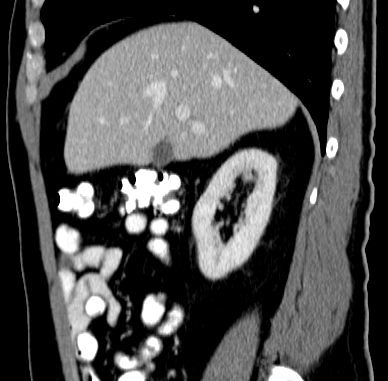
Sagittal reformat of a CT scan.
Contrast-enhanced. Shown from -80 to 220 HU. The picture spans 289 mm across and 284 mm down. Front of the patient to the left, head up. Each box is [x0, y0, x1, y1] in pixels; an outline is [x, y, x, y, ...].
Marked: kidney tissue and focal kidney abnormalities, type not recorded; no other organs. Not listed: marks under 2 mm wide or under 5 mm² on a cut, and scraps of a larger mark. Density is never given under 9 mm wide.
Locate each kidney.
Right kidney tissue: [191, 147, 279, 282].
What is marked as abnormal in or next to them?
No focal abnormality is marked in the right kidney on this image.